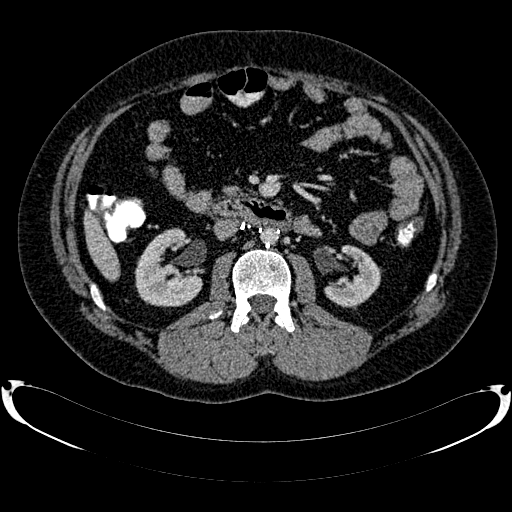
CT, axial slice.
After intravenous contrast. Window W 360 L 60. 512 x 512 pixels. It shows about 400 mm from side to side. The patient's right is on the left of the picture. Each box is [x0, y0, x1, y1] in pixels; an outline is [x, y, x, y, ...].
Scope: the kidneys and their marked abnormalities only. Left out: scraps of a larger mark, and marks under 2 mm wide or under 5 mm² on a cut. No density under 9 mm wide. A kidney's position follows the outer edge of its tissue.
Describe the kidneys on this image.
Right kidney tissue: [134, 227, 203, 308], cut through its mid portion. Left kidney tissue: [323, 243, 382, 308].
No abnormality is recorded in either kidney on this cut.